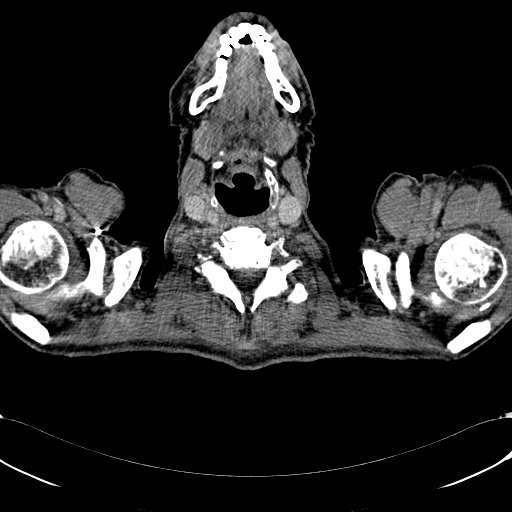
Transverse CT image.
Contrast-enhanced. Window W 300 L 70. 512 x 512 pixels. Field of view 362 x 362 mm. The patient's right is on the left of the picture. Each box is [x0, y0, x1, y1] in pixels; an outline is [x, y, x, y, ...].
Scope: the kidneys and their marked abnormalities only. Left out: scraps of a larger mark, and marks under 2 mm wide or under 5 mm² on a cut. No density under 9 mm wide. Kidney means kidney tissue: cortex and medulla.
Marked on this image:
The slice lies above the level of the kidneys, by about 31 cm; no kidney tissue is cut.